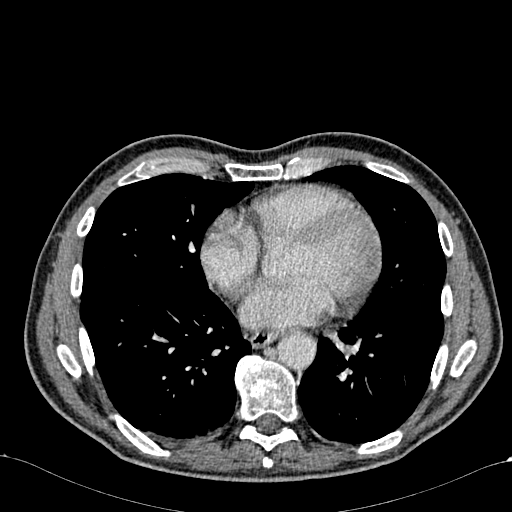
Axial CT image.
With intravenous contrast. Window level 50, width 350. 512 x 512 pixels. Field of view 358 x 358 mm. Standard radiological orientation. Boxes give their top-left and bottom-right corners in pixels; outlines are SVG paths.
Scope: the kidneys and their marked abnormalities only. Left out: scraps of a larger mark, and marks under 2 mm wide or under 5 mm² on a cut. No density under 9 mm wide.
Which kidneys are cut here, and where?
The slice lies above the level of the kidney, by about 11 cm; no kidney tissue is cut.
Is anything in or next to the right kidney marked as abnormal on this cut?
No.
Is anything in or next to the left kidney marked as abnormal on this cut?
No.